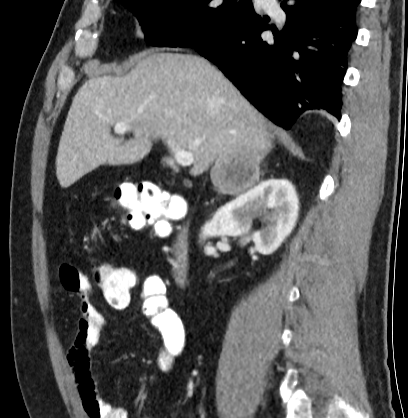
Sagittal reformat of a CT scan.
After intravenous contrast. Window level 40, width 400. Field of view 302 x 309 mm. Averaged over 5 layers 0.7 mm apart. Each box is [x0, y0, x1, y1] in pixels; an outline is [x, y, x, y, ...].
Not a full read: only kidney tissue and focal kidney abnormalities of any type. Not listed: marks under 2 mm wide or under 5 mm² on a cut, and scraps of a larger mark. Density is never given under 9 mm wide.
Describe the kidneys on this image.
Right kidney tissue: outline [272, 178, 285, 178, 295, 189, 298, 200, 298, 215, 296, 223, 291, 233, 274, 253, 269, 255, 262, 255, 254, 249, 254, 244, 252, 240, 253, 233, 267, 223, 267, 221, 263, 217, 259, 217, 255, 219, 251, 223, 250, 229, 247, 233, 226, 237, 210, 236, 204, 240, 203, 239, 203, 228, 214, 216, 215, 213, 233, 199, 248, 191, 256, 184].
[{"finding": "mass next to the right kidney", "size": "41 by 31 mm", "density": "about 55 HU inside, hypodense to the adjacent parenchyma (180 HU)", "notes": "probably adrenal", "location": "[210, 154, 264, 196]"}]